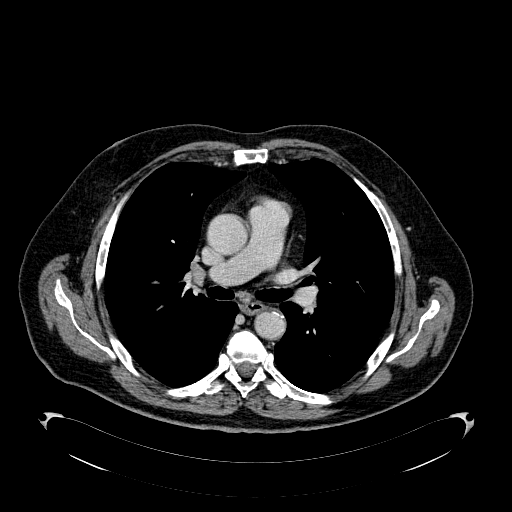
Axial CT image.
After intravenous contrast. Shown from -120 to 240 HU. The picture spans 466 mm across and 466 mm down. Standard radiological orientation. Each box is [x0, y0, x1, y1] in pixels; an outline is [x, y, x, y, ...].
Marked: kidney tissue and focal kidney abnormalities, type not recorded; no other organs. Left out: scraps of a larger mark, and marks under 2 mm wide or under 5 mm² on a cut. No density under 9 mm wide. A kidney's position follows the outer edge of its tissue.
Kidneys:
This slice is about 19 cm above the level of the kidneys and shows no kidney.